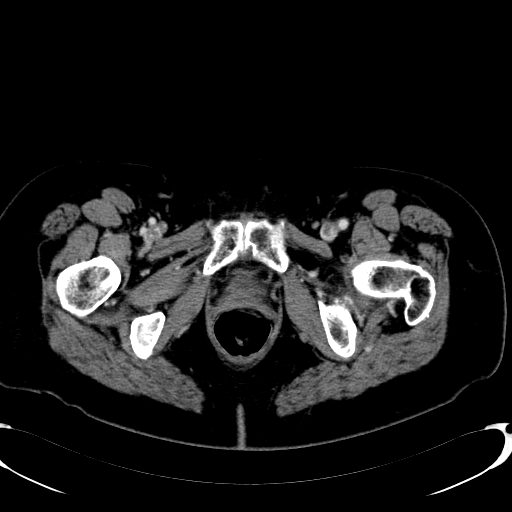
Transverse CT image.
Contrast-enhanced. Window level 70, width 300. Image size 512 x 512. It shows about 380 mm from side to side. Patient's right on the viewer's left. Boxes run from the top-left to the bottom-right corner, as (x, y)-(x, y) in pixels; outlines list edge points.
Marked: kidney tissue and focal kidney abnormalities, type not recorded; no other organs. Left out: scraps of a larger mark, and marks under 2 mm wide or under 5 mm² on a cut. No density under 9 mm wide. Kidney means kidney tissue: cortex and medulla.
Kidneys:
This slice is about 18 cm below the level of the kidneys and shows no kidney.